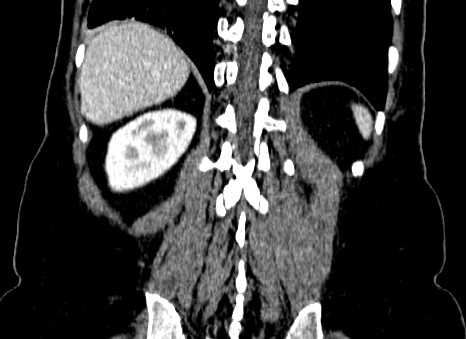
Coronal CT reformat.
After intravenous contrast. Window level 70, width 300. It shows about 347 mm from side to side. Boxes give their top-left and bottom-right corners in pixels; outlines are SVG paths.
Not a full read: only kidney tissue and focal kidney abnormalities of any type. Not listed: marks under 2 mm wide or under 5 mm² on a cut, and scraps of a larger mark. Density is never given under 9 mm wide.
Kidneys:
Right kidney x1=104 y1=107 x2=198 y2=191. The left kidney is not seen on this cut.
No focal abnormality is marked in the right kidney on this image.